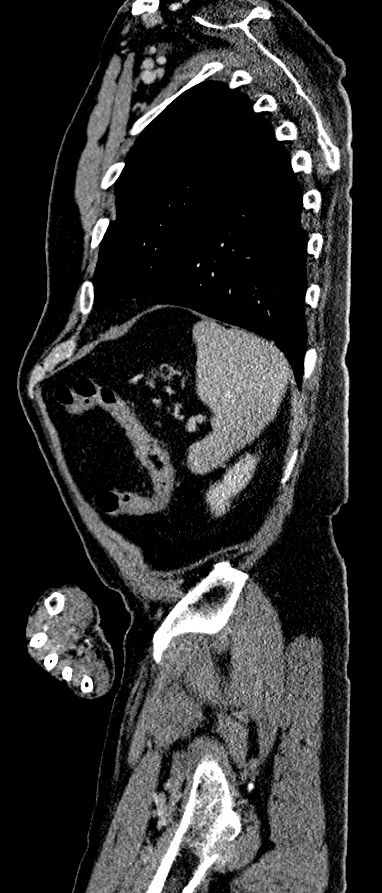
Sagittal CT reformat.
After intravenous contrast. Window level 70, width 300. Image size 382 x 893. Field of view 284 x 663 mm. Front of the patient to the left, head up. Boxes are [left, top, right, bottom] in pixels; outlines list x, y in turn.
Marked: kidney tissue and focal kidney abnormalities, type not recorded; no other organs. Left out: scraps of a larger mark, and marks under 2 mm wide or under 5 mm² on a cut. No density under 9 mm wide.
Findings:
The left renal parenchyma is at [204, 453, 260, 516].
No focal abnormality is marked in the left kidney on this image.